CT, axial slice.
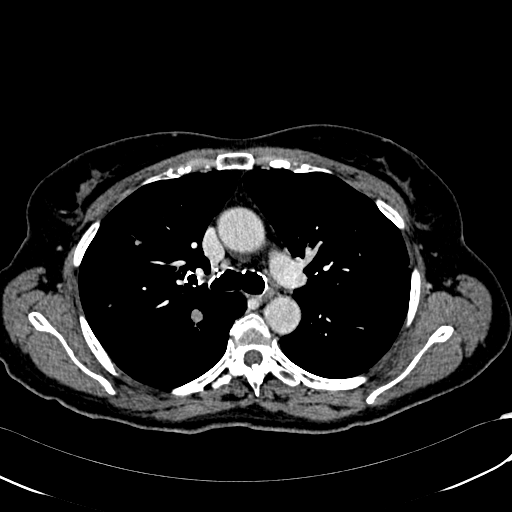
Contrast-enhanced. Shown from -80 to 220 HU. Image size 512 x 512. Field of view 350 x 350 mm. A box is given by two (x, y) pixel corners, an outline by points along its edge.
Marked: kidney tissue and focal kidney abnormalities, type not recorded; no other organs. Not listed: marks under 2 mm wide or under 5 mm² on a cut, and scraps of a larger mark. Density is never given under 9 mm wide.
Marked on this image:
This slice is roughly 18 cm above the level of the kidneys and shows no kidney.